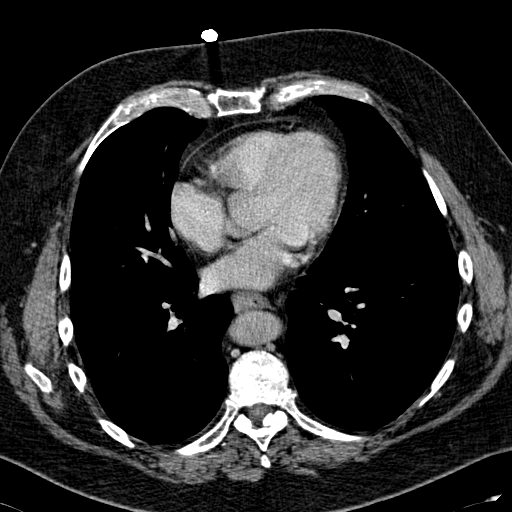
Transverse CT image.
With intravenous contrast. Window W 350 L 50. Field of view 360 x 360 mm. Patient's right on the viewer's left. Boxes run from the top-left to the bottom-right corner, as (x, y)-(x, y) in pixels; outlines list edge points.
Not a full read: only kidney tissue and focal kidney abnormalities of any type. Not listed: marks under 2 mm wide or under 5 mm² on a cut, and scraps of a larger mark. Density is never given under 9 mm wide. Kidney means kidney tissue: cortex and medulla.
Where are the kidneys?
The slice lies above the level of the kidneys, by roughly 11 cm; no kidney tissue is cut.
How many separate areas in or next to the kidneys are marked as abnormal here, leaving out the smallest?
None.